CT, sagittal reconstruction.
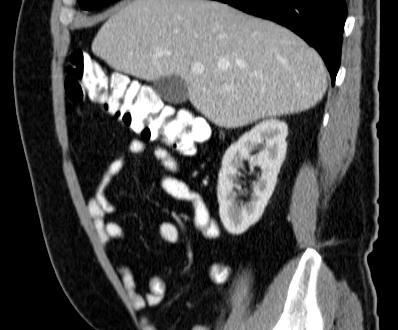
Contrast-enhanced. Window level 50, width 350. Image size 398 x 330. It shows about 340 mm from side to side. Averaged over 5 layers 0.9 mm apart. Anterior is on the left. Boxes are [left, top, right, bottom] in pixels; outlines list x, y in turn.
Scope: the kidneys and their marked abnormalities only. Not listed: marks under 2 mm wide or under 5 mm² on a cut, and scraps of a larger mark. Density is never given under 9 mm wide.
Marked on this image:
The right renal parenchyma is at [215, 118, 290, 237].
Abnormality of the right kidney, at [232, 163, 237, 168]; seen only at its margin on this cut.